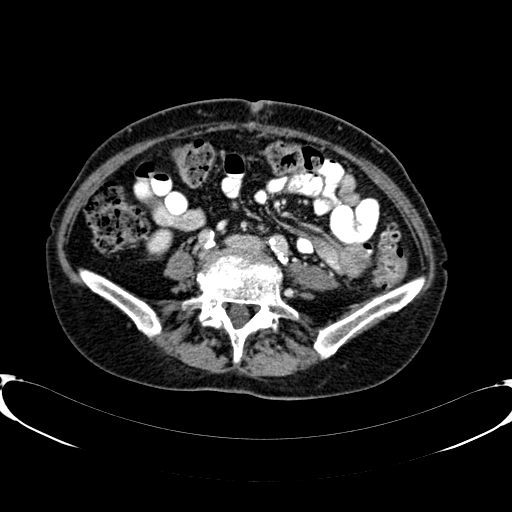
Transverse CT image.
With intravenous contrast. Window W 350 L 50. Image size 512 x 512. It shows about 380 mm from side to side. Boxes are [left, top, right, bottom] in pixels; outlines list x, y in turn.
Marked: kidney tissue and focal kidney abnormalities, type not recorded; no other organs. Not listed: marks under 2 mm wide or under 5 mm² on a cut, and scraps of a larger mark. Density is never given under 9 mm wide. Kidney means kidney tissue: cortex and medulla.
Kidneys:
Right kidney tissue: outline [159, 230, 170, 230, 172, 233, 172, 241, 170, 248, 163, 255, 151, 255, 148, 252, 147, 248, 148, 240, 156, 232, 158, 232], at the level of its lower third. No left kidney on this image.
No focal abnormality is marked in the right kidney on this image.